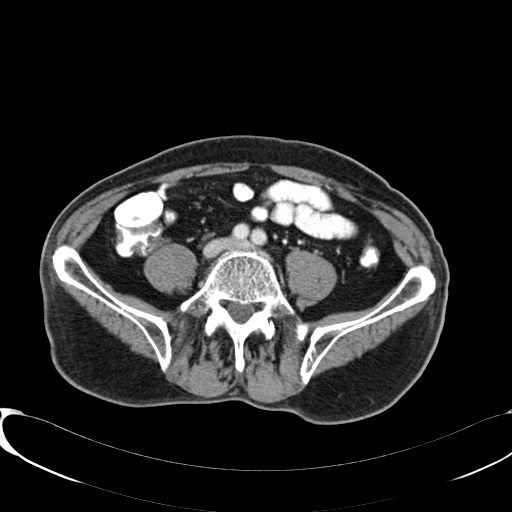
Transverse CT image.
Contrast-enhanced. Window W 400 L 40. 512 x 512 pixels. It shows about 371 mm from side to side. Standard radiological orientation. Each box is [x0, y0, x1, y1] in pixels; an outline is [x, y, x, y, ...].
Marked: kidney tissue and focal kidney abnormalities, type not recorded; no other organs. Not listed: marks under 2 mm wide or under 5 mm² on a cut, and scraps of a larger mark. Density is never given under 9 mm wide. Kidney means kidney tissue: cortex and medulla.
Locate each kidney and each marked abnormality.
No kidney is on this slice, which lies about 6 cm below the level of the kidneys.